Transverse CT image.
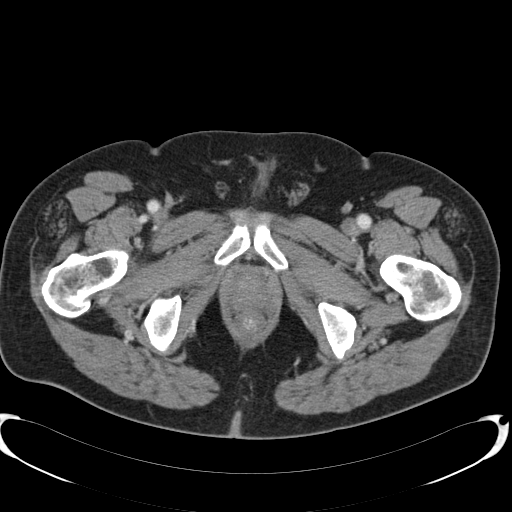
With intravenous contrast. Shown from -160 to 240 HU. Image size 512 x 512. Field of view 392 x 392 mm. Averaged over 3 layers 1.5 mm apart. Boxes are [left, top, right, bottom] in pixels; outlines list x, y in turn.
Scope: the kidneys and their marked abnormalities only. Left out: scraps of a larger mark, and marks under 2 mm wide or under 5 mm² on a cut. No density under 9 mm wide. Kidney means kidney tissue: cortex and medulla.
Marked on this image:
The slice lies below the level of the kidneys, by roughly 18 cm; no kidney tissue is cut.